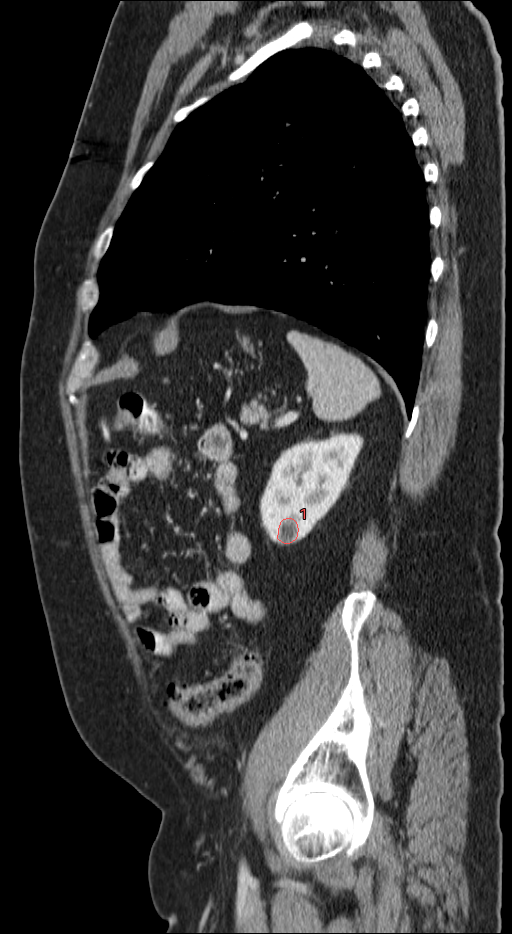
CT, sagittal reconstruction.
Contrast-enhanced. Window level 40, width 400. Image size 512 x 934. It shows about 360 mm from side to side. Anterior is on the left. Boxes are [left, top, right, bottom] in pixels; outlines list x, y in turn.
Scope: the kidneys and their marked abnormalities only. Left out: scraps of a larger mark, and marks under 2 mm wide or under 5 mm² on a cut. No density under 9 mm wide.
Left kidney tissue: outline [339, 433, 346, 433, 350, 435, 355, 433, 361, 437, 363, 443, 345, 488, 337, 498, 334, 505, 314, 526, 305, 538, 297, 542, 293, 542, 292, 541, 296, 536, 297, 531, 295, 523, 293, 521, 284, 521, 280, 529, 279, 536, 285, 543, 280, 544, 276, 542, 269, 536, 266, 531, 263, 524, 260, 509, 262, 496, 272, 474, 274, 464, 283, 452, 292, 446, 304, 441, 324, 441].
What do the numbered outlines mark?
1. Abnormality of the left kidney, lower third, 1.6 x 1.2 cm, average density 15 HU, darker than the nearby kidney tissue (about 165 HU).